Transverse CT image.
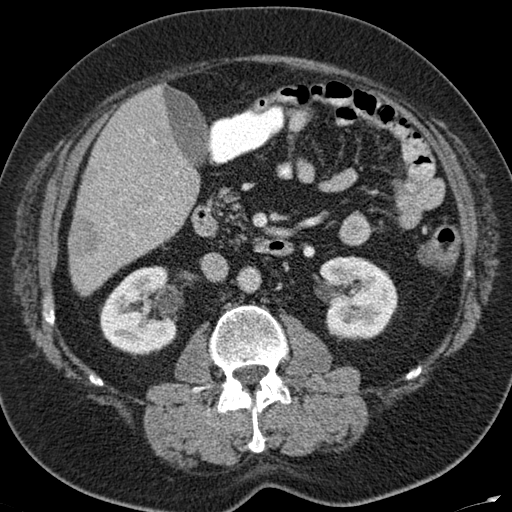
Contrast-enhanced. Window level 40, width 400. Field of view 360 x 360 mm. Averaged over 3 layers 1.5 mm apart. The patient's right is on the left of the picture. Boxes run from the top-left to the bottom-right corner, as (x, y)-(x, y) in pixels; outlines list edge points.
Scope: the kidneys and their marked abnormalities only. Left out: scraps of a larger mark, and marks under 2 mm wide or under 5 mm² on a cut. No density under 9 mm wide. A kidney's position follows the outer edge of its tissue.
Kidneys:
Right kidney tissue: (99, 265)-(177, 356); the slice crosses its middle third. Left kidney (318, 255)-(399, 339); the slice crosses its middle third.
No focal abnormality is marked in either kidney on this image.